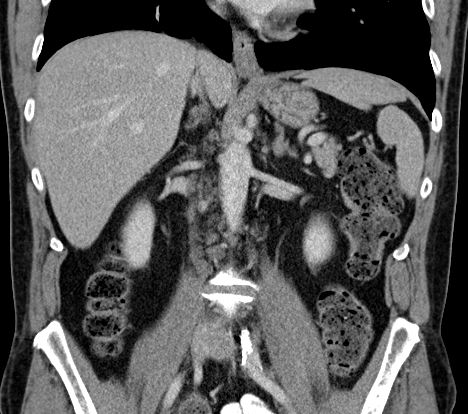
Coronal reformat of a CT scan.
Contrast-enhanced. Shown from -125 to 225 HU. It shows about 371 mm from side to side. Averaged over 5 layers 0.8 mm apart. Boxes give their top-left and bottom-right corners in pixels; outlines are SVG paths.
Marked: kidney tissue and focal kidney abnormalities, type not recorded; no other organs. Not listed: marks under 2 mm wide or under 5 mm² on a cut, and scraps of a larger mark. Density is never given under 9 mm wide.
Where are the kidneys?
Right kidney x1=121 y1=201 x2=157 y2=269. Left kidney tissue: x1=300 y1=216 x2=337 y2=267.
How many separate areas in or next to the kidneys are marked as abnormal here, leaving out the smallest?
None.
No focal abnormality is marked in either kidney on this image.